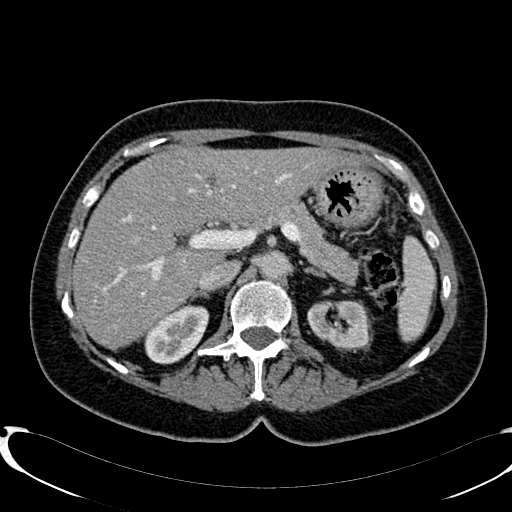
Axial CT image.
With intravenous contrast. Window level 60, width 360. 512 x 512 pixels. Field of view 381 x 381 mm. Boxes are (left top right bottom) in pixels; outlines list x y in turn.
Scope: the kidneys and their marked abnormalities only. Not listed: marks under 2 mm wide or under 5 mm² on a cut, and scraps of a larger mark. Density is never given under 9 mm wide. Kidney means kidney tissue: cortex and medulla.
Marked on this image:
Right kidney tissue: outline (187 306 194 306 195 308 204 308 207 310 208 323 202 339 195 346 195 348 192 351 190 351 183 359 176 361 172 364 156 363 148 356 148 353 146 352 145 341 148 332 169 314 174 313 177 310 186 308), cut through its upper third. Left kidney tissue: outline (320 301 331 302 331 308 327 311 327 314 325 315 325 319 328 323 331 324 329 326 330 326 339 326 342 332 346 332 349 328 349 326 346 321 339 317 339 314 337 313 337 302 355 301 363 306 366 310 368 317 368 326 370 327 368 330 368 335 370 336 370 341 368 342 367 347 357 349 356 351 348 351 347 349 337 348 328 341 318 337 310 328 307 320 307 313 313 304).
No focal abnormality is marked in either kidney on this image.